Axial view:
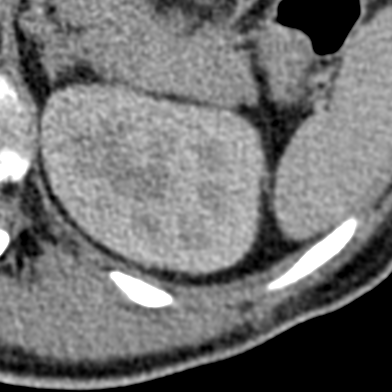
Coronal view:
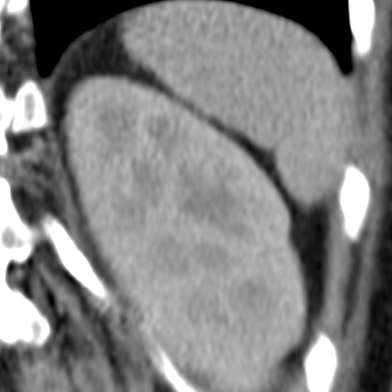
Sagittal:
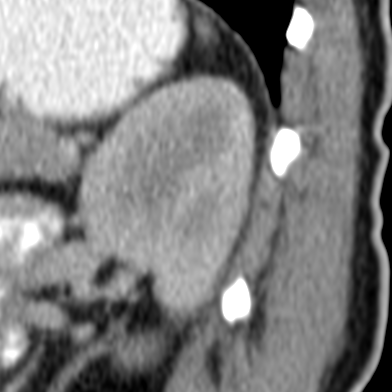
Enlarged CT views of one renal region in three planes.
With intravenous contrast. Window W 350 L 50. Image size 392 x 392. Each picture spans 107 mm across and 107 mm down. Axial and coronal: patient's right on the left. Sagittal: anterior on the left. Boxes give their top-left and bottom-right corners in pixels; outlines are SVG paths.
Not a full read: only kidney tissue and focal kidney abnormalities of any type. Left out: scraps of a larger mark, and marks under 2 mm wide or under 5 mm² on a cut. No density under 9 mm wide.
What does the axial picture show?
Left kidney tissue: outline M73 85H103L106 90H123L136 95H151L154 100H162L165 103L200 105L204 108H219L239 113L253 131L258 134L261 140V150L266 153V179L261 182V216L258 220V234L253 237L250 250L240 260L232 263L229 268H220L219 273H186L176 268H156L138 260H129L122 253L109 250L107 245L94 240L88 232H84L80 221L67 213L62 198L57 195L54 185L49 182V172L41 158V112L46 109L50 95L62 90H70Z, cut through its upper pole.
The left kidney shows no marked abnormality here.
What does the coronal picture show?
Left kidney tissue: outline M93 77H127L138 86L153 88L164 97L180 105L229 138L259 166L261 172L269 178L278 194L283 198L290 220L292 254L302 291V315L298 332L279 358L284 382L269 391H224L197 378L178 357L144 326L101 255L86 218L79 179L68 141L72 100L83 83Z.
No focal abnormality is marked in the left kidney on this image.
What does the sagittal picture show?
Left kidney tissue: outline M195 77H230L242 90L251 116L252 174L242 226L226 268L213 294L186 322L175 324L162 315L156 286L151 275L132 267L111 254L97 250L92 245L83 228L79 213L80 190L96 156L125 115L141 100L153 97L160 89L171 87Z.
No focal abnormality is marked in the left kidney on this image.